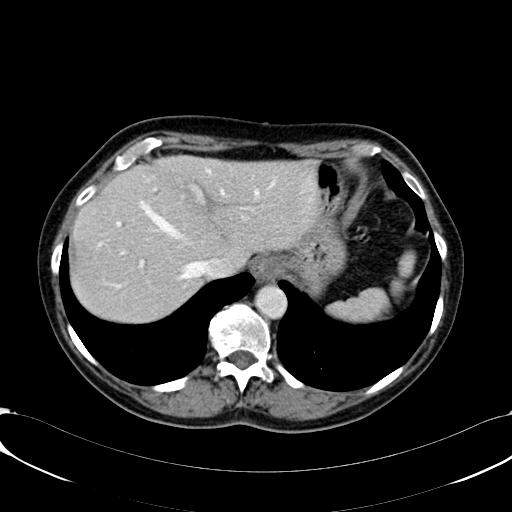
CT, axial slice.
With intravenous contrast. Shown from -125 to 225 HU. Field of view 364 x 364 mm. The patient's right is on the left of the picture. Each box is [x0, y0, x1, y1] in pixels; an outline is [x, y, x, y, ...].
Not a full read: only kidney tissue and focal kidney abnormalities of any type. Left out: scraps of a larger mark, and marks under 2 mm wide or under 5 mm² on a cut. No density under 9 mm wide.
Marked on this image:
The slice lies above the level of the kidneys, by about 5 cm; no kidney tissue is cut.